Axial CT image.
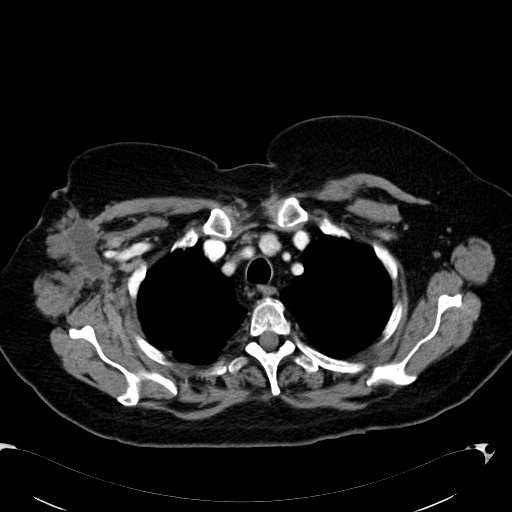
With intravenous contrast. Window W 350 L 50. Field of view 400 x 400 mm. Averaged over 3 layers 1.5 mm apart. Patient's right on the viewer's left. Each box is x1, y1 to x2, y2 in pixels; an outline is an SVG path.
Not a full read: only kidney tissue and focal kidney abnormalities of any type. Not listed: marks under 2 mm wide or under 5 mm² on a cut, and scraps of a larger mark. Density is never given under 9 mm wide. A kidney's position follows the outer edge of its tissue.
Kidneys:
This slice is roughly 21 cm above the level of the kidneys and shows no kidney.